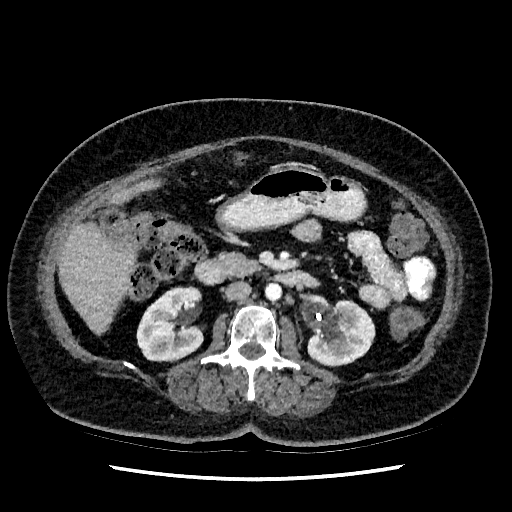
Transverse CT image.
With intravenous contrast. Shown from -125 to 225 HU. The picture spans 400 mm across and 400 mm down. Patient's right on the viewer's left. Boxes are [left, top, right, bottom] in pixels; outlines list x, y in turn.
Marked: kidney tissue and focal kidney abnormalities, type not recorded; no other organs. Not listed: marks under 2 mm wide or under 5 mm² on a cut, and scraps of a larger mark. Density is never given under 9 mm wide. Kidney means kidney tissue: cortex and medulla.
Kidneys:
Right kidney tissue: outline [174, 288, 197, 289, 200, 292, 201, 298, 196, 303, 185, 304, 180, 308, 178, 315, 174, 319, 171, 319, 169, 320, 174, 325, 173, 331, 177, 335, 183, 328, 191, 328, 192, 326, 198, 326, 202, 329, 203, 343, 202, 342, 195, 351, 181, 358, 180, 360, 147, 360, 143, 355, 141, 348, 138, 346, 138, 326, 140, 325, 142, 317, 145, 314, 147, 308, 152, 303, 158, 300, 161, 296, 163, 296, 166, 292, 171, 291]; the slice crosses its middle third. Left kidney tissue: outline [339, 301, 351, 301, 364, 308, 371, 317, 372, 322, 375, 326, 374, 340, 369, 351, 357, 360, 346, 365, 329, 366, 321, 364, 311, 357, 308, 351, 308, 342, 317, 333, 323, 333, 328, 340, 337, 337, 339, 332, 339, 317, 337, 303]; the slice crosses its middle third.
No focal abnormality is marked in either kidney on this image.